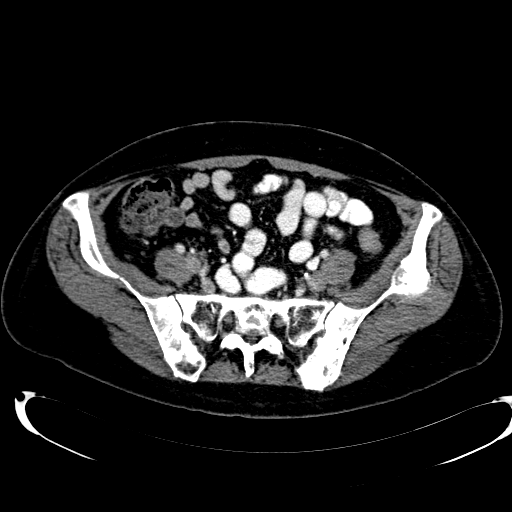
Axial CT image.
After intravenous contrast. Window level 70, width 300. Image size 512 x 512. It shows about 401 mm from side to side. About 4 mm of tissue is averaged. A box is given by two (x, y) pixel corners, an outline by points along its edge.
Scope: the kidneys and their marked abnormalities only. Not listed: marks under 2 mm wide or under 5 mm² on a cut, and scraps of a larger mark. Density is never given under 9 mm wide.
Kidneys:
This slice is roughly 4 cm below the level of the kidneys and shows no kidney.